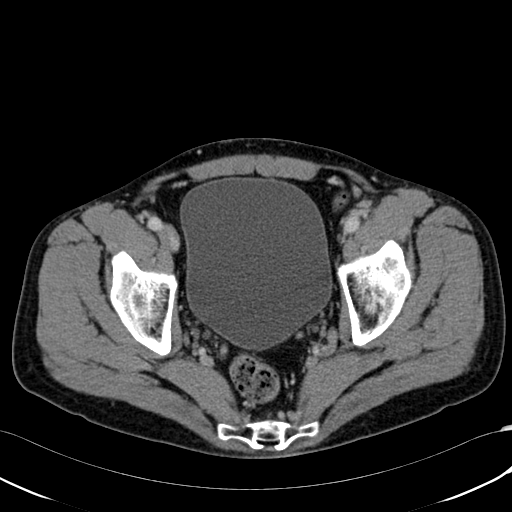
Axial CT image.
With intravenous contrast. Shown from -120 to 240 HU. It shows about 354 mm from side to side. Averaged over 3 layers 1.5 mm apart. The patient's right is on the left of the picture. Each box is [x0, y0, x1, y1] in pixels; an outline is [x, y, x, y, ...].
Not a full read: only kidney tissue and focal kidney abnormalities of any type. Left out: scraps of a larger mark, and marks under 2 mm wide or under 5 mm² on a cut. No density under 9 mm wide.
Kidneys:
No kidney is on this slice, which lies about 14 cm below the level of the kidneys.